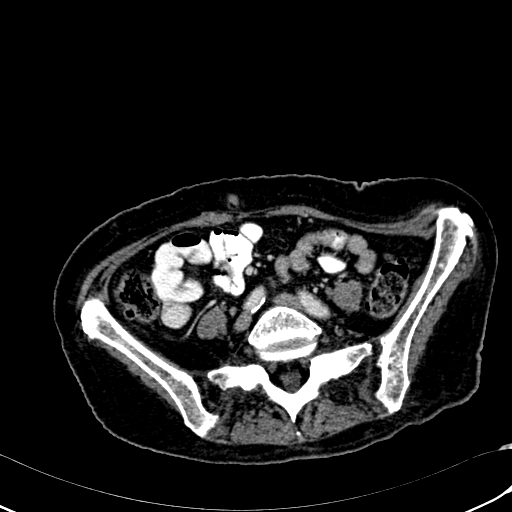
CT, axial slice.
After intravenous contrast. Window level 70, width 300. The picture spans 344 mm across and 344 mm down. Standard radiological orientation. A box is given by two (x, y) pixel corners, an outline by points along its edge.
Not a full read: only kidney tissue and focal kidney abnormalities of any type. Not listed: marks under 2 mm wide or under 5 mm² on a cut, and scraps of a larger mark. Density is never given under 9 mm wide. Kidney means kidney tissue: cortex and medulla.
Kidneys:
This slice is about 4 cm below the level of the kidneys and shows no kidney.